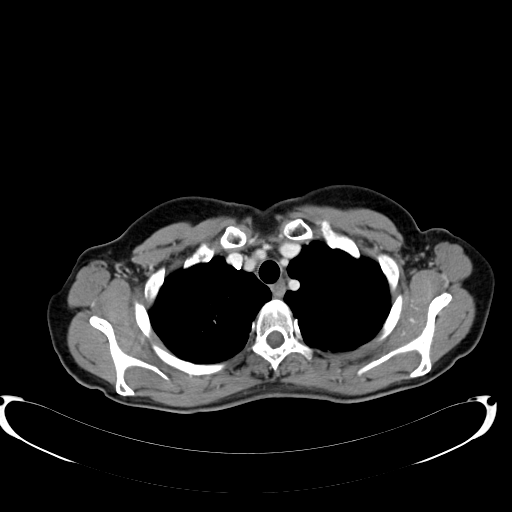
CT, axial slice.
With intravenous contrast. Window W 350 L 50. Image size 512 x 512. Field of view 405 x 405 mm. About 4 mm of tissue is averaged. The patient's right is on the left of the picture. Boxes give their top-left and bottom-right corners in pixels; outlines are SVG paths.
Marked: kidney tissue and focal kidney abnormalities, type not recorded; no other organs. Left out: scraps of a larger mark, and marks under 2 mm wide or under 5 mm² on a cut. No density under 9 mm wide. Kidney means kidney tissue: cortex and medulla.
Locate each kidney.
This slice is roughly 23 cm above the level of the kidney and shows no kidney.
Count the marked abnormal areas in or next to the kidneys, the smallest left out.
None.